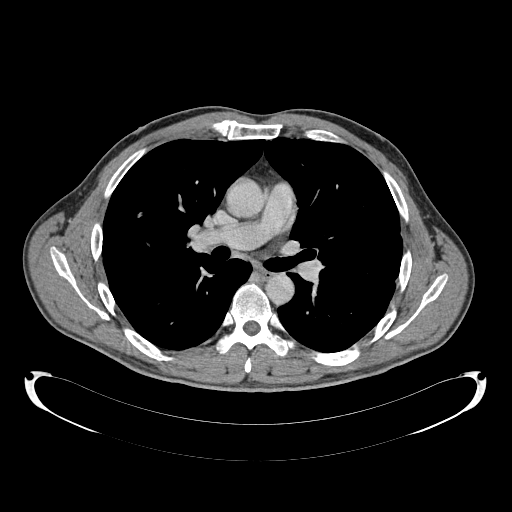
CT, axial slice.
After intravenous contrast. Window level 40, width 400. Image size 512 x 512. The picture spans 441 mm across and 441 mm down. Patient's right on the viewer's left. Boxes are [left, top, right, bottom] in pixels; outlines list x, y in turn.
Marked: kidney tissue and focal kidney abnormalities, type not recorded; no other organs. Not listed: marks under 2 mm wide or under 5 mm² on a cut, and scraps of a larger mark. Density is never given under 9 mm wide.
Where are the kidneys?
This slice is roughly 16 cm above the level of the kidneys and shows no kidney.
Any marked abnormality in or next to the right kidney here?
No.
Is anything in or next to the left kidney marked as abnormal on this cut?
No.